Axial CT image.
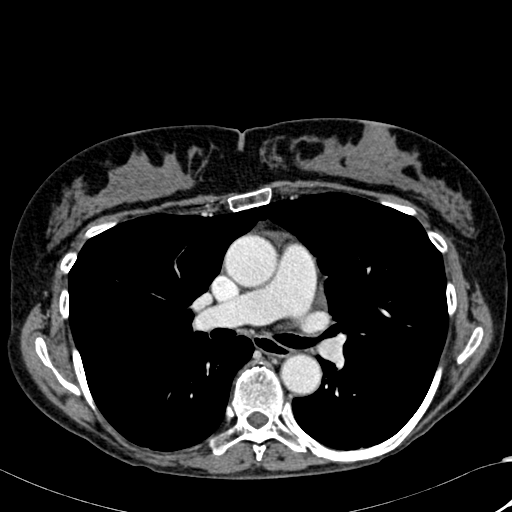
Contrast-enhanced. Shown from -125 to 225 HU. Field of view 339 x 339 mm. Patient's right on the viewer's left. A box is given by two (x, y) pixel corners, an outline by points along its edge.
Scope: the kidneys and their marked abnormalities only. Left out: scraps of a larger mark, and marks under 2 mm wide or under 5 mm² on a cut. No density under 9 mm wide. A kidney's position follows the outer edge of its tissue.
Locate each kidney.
The slice lies above the level of the kidney, by about 14 cm; no kidney tissue is cut.
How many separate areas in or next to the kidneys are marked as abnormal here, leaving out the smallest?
None.